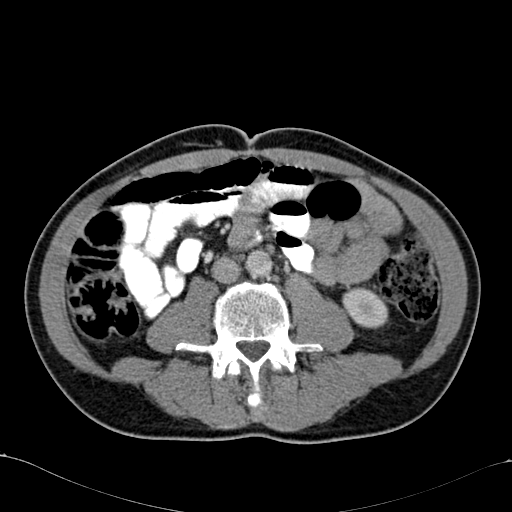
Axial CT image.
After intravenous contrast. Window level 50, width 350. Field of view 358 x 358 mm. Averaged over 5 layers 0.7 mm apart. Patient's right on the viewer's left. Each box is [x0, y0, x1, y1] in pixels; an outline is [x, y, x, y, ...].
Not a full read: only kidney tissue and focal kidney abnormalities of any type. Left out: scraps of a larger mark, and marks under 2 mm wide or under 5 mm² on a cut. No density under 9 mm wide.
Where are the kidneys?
The right kidney is not seen on this cut. Left kidney [341, 287, 391, 330]; the slice crosses its lower third.
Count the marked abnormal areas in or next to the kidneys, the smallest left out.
None.
The left kidney shows no marked focal abnormality here.